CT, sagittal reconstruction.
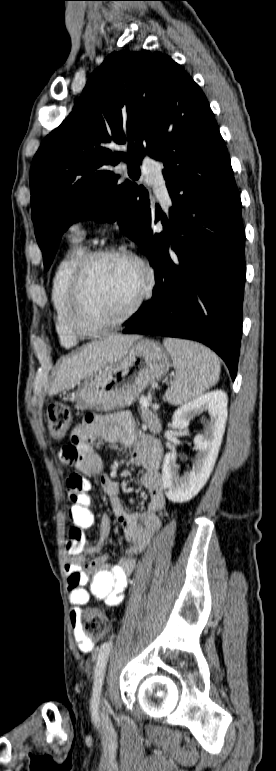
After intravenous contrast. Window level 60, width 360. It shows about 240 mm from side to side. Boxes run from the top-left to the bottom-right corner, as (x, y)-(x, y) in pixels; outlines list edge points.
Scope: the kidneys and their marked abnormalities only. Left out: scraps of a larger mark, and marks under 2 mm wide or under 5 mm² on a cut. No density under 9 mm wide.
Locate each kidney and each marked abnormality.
Left kidney tissue: outline (222, 390) (227, 391) (228, 396) (226, 430) (222, 437) (223, 438) (220, 445) (219, 453) (209, 476) (209, 480) (198, 494) (189, 501) (186, 503) (174, 503) (170, 501) (165, 493) (169, 490) (167, 488) (164, 490) (162, 486) (162, 465) (165, 459) (165, 455) (169, 451) (177, 452) (178, 461) (176, 462) (179, 465) (179, 476) (183, 477) (186, 474) (187, 470) (191, 468) (195, 461) (200, 457) (198, 452) (192, 447) (195, 443) (193, 438) (195, 434) (203, 434) (207, 431) (205, 430) (205, 424) (210, 415) (209, 412) (202, 412) (201, 415) (198, 415) (190, 423) (187, 430) (184, 432) (176, 432) (179, 428) (173, 425) (172, 422) (173, 415) (175, 414) (175, 410) (183, 403) (191, 401) (199, 396) (202, 396) (211, 391).
Left renal focal abnormality, at (164, 487)-(170, 493); smaller than 5 mm in this plane.